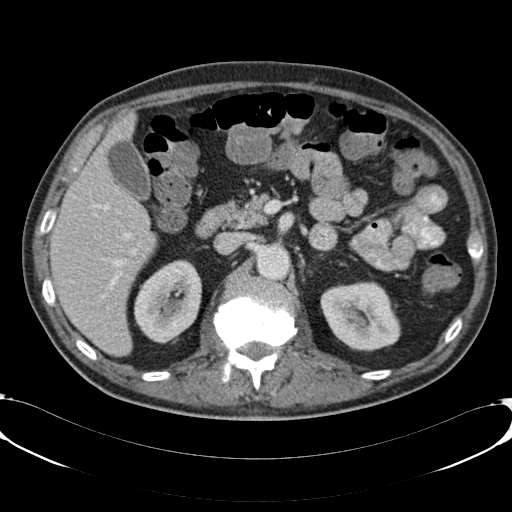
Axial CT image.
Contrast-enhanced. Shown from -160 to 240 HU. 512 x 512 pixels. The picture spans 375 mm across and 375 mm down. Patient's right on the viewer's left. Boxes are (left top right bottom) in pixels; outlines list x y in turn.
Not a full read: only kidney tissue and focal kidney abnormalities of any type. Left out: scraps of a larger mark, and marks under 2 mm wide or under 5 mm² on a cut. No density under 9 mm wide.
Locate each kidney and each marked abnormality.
The right renal parenchyma is at (134 259 203 344). Left kidney (319 281 402 352); the slice crosses its upper pole.
No focal abnormality is marked in either kidney on this image.